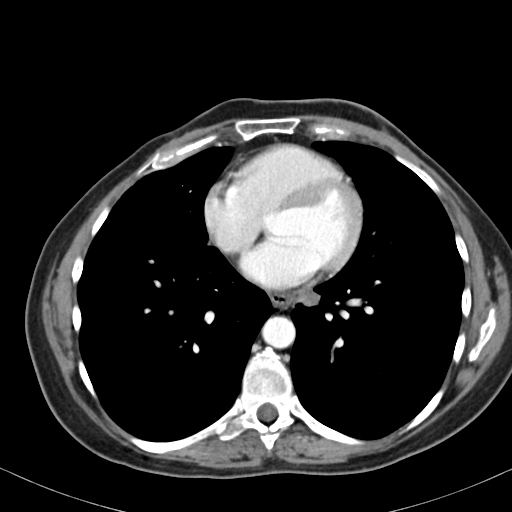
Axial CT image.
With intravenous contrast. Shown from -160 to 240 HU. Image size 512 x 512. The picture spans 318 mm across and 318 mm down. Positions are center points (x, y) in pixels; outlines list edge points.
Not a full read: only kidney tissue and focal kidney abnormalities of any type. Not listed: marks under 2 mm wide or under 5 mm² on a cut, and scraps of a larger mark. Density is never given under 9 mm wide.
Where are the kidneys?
No kidney is on this slice, which lies roughly 10 cm above the level of the kidneys.
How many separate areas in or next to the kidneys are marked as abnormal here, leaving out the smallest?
None.